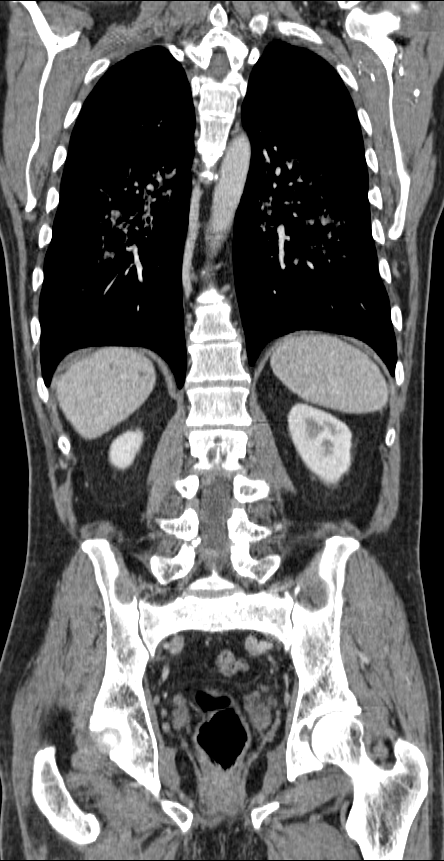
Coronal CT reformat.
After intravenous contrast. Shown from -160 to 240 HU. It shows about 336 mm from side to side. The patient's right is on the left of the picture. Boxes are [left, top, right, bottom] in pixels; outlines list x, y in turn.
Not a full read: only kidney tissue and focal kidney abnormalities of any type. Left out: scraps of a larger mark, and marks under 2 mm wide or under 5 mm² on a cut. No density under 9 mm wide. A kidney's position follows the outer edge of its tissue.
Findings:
Right kidney [108, 430, 143, 471]. Left kidney [286, 402, 353, 487].
8 by 5 mm abnormality of the left kidney, lateral part, at [348, 444, 357, 456].
The right kidney shows no marked abnormality here.